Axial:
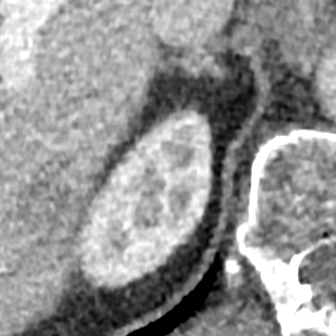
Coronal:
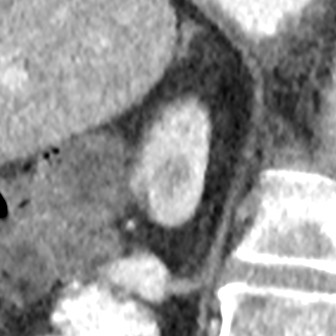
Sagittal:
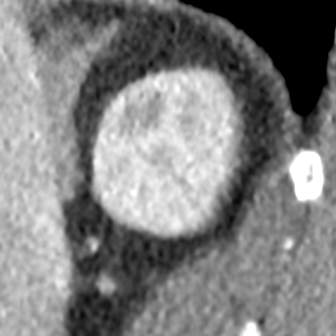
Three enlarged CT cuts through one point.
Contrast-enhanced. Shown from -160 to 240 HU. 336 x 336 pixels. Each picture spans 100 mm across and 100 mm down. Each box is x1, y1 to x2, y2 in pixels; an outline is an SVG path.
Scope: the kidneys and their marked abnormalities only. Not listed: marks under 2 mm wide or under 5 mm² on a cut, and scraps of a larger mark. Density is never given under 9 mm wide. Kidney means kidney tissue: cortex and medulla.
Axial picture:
Right kidney tissue: outline M188 111L194 112L198 117L204 118L206 123L208 122L211 135V188L208 199L205 202L204 214L198 220L194 230L190 232L187 239L163 263L158 265L154 271L119 285H107L93 279L83 269L80 253L76 250V242L80 240L83 223L87 221L93 199L97 197V193L104 187L107 178L111 176L114 168L121 163L133 145L144 138L150 128L160 124L166 118L173 115H182Z; the slice crosses its upper third.
The right kidney shows no marked focal lesion here.
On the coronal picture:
Right kidney tissue: outline M188 102L194 103L204 113L208 127V155L204 170V180L196 207L187 220L175 225L164 224L155 217L149 207L145 189L138 175L139 163L142 149L157 120L172 106Z.
No focal abnormality is marked in the right kidney on this image.
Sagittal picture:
Right kidney tissue: outline M185 69H197L214 74L230 94L234 115V151L230 177L221 188L214 211L209 219L185 232L155 233L141 227L121 223L104 207L93 180L94 150L104 115L110 104L122 90L138 83L143 78L161 71Z.
The right kidney shows no marked focal lesion here.